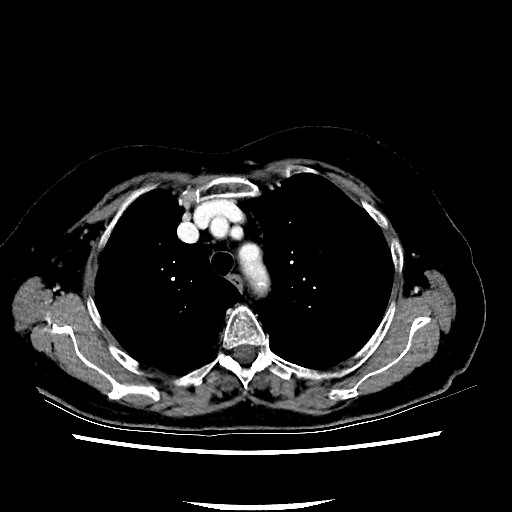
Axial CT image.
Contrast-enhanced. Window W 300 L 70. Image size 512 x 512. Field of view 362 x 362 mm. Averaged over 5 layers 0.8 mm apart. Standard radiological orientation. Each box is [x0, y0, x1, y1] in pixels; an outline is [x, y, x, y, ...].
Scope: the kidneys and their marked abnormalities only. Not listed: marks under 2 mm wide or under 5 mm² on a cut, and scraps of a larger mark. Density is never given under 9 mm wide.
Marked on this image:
This slice is about 21 cm above the level of the kidneys and shows no kidney.